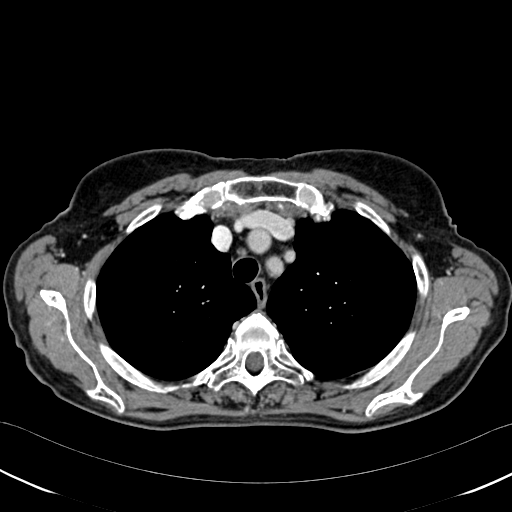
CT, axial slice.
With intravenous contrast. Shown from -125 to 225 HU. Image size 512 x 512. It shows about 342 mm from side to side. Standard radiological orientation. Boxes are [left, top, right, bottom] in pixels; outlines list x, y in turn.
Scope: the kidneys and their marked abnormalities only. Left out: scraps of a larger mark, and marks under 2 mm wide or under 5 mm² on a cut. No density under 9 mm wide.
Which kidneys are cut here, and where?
The slice lies above the level of the kidneys, by about 21 cm; no kidney tissue is cut.
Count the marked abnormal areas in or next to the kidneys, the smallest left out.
None.